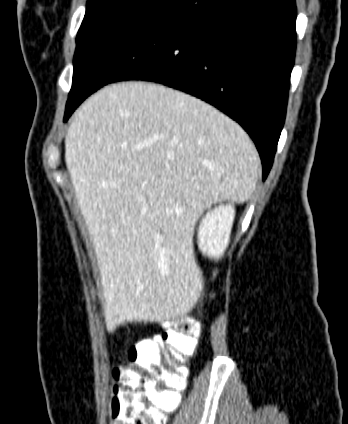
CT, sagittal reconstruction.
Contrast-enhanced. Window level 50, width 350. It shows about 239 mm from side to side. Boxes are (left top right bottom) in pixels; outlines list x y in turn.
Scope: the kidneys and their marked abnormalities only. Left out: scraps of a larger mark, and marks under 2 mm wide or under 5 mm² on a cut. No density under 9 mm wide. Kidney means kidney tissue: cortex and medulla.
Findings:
Right kidney tissue: outline (219 206 229 206 234 211 234 220 229 231 227 247 220 256 210 256 207 252 203 251 203 248 200 244 200 224 210 212).
No focal abnormality is recorded in the right kidney on this cut.